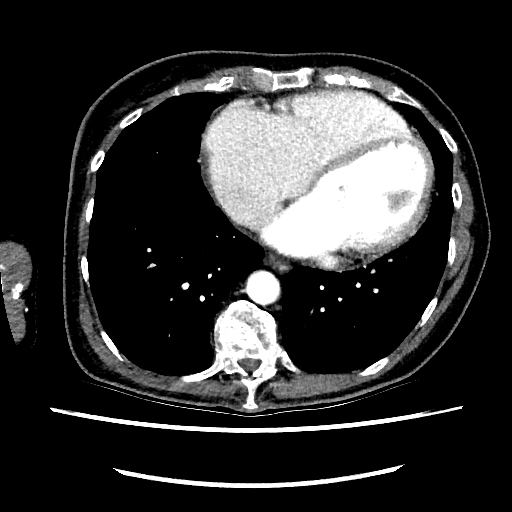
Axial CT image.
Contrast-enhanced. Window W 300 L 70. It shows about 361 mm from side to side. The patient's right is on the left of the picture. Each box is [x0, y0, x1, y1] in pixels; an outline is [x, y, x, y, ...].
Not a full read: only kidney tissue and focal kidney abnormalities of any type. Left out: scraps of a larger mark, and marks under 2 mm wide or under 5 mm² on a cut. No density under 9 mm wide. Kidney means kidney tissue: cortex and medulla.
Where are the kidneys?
This slice is roughly 3 cm above the level of the kidneys and shows no kidney.
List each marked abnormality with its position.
None.